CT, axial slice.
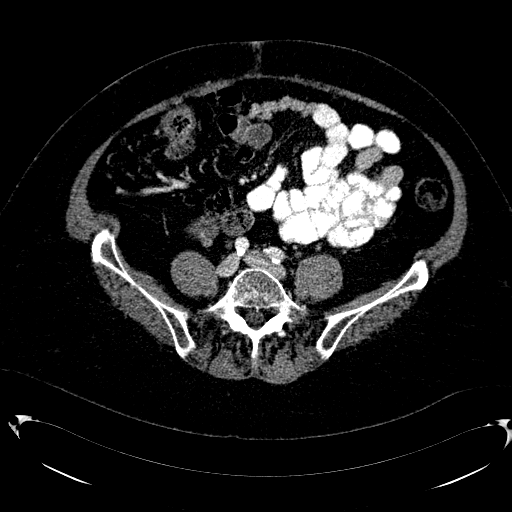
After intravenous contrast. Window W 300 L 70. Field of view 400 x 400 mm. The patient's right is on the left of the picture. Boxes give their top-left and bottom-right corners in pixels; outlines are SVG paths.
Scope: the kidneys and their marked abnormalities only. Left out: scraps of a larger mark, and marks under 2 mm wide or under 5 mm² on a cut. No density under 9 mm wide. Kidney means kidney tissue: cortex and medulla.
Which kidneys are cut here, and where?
This slice is less than 3 cm below the level of the kidneys and shows no kidney.
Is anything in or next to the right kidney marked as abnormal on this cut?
No.
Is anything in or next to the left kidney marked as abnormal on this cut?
No.